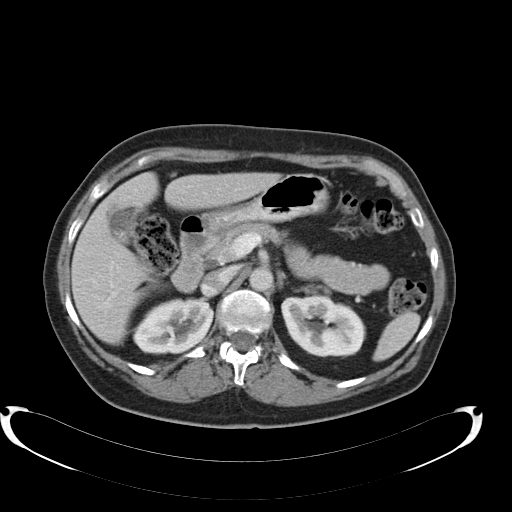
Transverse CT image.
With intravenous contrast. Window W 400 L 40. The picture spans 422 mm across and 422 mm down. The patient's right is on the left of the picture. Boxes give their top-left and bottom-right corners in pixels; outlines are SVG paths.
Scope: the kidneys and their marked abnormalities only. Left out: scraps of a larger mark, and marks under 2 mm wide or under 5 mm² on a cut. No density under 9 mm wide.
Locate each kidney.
The right renal parenchyma is at x1=133 y1=298 x2=216 y2=355. Left kidney x1=279 y1=294 x2=367 y2=359.
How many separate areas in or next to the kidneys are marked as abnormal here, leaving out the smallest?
None.
No focal abnormality is marked in either kidney on this image.